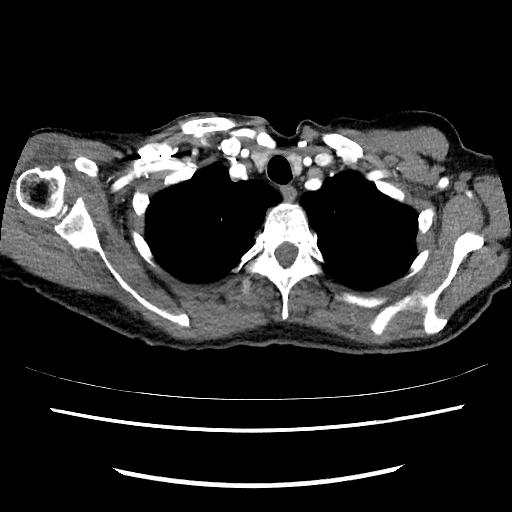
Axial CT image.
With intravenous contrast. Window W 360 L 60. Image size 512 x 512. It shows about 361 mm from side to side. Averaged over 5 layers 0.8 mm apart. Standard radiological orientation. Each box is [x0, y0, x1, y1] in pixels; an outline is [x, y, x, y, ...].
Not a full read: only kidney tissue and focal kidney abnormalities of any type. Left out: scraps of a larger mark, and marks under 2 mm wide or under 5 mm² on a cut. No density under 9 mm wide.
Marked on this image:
No kidney is on this slice, which lies roughly 20 cm above the level of the kidneys.